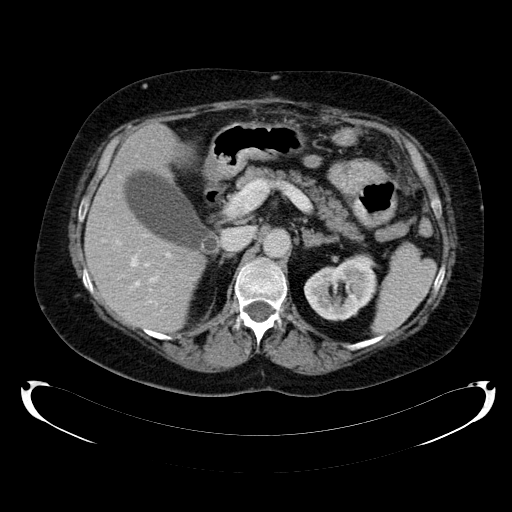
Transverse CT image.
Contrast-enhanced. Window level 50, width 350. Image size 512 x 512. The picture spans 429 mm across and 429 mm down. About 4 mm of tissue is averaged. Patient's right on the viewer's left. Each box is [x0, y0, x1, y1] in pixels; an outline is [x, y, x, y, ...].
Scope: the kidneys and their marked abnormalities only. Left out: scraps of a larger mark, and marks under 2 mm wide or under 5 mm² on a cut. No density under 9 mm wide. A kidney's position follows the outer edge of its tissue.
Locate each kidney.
The right renal fossa holds no kidney. Left kidney [302, 253, 378, 323]; the slice crosses its upper third.
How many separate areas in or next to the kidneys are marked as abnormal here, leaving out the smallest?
None.
No focal abnormality is marked in the left kidney on this image.